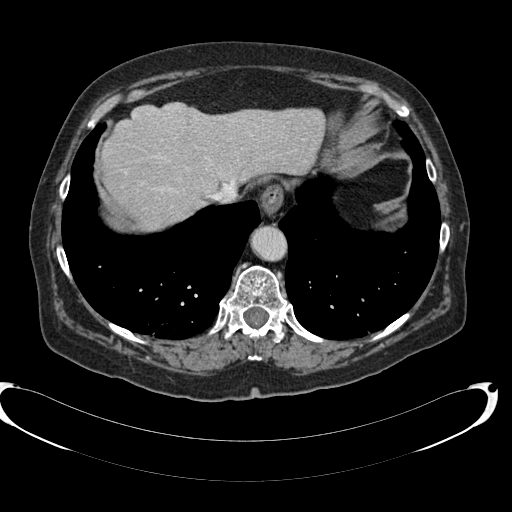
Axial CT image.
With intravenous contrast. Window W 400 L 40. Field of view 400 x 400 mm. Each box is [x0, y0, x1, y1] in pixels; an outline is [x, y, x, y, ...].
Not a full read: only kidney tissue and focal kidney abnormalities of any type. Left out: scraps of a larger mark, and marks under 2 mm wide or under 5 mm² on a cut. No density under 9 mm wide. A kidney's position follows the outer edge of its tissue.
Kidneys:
No kidney is on this slice, which lies about 5 cm above the level of the kidneys.